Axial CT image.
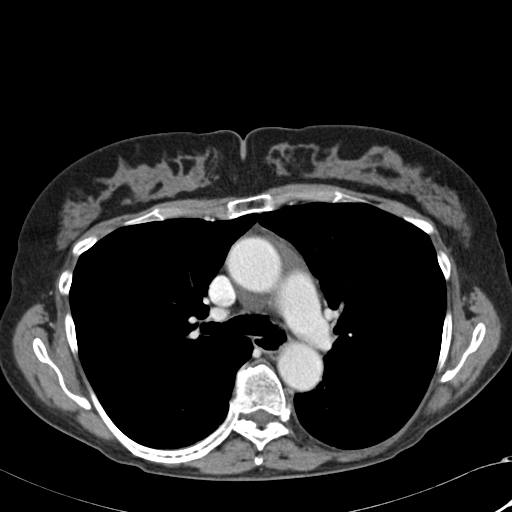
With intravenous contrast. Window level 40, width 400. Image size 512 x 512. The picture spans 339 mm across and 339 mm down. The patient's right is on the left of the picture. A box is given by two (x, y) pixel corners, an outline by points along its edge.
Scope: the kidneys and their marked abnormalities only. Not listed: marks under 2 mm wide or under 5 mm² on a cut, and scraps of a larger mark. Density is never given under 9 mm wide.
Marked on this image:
No kidney is on this slice, which lies roughly 16 cm above the level of the kidney.